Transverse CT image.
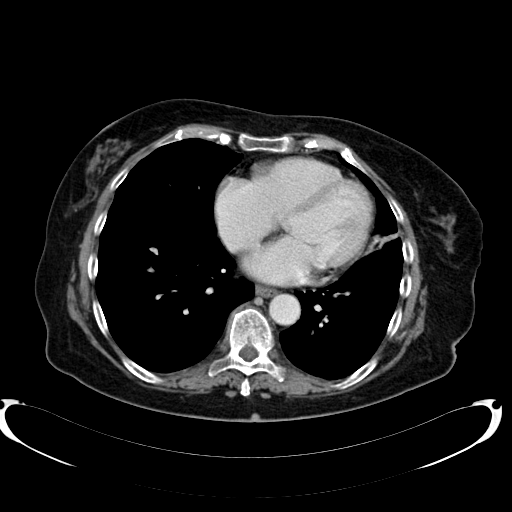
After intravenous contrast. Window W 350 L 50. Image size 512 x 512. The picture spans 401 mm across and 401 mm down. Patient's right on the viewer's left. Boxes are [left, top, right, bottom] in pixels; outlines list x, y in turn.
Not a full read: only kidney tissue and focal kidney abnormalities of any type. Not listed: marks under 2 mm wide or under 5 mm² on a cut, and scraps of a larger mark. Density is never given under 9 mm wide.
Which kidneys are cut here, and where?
No kidney is on this slice, which lies roughly 8 cm above the level of the kidneys.
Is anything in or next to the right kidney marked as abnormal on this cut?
No.
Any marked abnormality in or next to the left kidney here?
No.